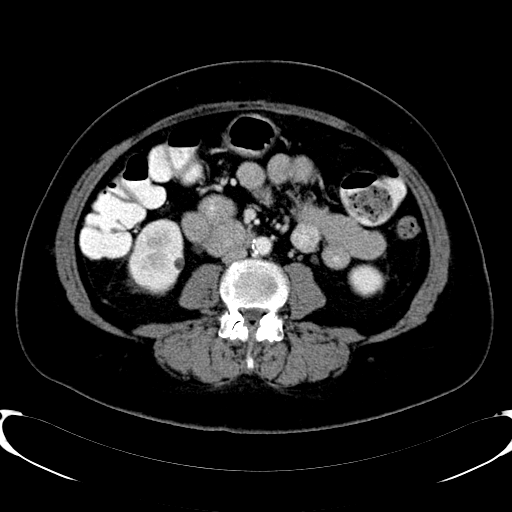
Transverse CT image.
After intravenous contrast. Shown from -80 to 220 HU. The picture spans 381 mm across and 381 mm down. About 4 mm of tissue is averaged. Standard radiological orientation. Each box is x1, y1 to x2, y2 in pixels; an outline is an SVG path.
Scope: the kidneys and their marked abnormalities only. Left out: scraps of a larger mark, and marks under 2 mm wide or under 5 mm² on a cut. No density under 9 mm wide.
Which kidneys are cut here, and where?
Right kidney tissue: outline M161 219L174 221L173 222L177 224V226L179 227L181 237L183 238L184 258H178L174 263L175 267L181 271L177 275L175 284L172 288L169 289L167 292L156 293L138 284L137 279L134 277L133 272L130 270L129 262L130 258L132 257L138 235L148 224Z. Left kidney tissue: outline M363 265L372 266L375 269L379 270L384 278L383 288L379 292L372 294L371 296H361L360 294L356 293L352 289L351 285L349 284V273L351 272L352 269Z, at the level of its lower pole.
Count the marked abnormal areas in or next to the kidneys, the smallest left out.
One.
- 10 by 8 mm focal lesion of the right kidney, medial part, at x1=173 y1=256 x2=186 y2=272.
No focal lesion is recorded in the left kidney on this cut.